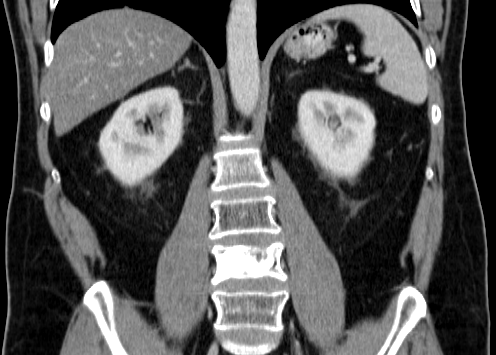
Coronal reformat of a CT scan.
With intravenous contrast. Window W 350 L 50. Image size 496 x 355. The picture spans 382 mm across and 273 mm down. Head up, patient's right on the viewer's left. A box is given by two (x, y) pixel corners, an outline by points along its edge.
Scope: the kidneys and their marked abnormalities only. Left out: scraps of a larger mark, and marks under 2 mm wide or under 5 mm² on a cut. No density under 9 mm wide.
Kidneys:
Right kidney tissue: outline (162, 86) (169, 86) (171, 88) (175, 88) (178, 90) (183, 104) (183, 130) (181, 134) (180, 144) (156, 171) (138, 183) (124, 184) (109, 171) (107, 165) (99, 152) (99, 143) (102, 131) (115, 111) (122, 103) (129, 98) (142, 92) (152, 88) (159, 88). Left kidney tissue: outline (309, 90) (330, 90) (335, 93) (345, 94) (353, 97) (366, 105) (371, 110) (376, 119) (373, 141) (370, 146) (369, 153) (362, 160) (356, 171) (350, 175) (342, 175) (329, 168) (301, 140) (298, 107) (300, 98) (304, 92).
Focal abnormality of the right kidney, at (156, 131)-(166, 137); seen only at its margin on this cut.
The left kidney shows no marked focal abnormality here.